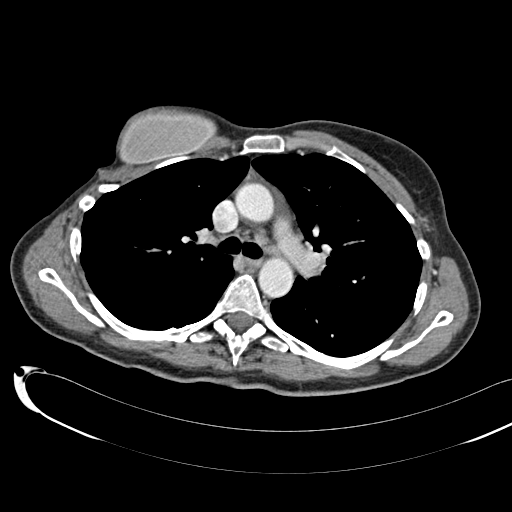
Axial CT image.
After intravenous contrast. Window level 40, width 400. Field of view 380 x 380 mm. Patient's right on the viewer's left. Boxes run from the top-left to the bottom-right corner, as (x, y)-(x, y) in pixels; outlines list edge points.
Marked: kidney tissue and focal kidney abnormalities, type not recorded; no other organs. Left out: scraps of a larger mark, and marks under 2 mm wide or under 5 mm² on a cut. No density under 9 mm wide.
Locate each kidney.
No kidney is on this slice, which lies roughly 15 cm above the level of the kidneys.
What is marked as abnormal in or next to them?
None.